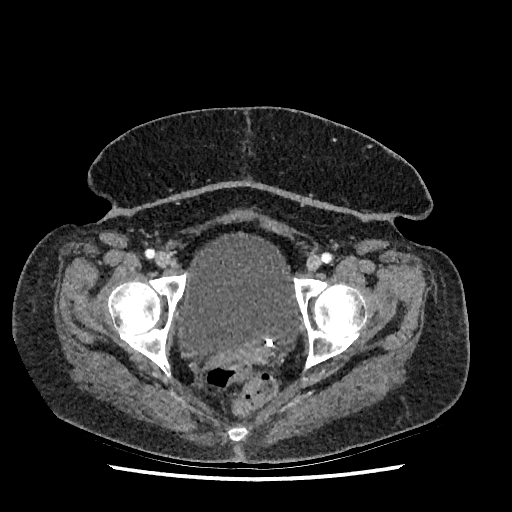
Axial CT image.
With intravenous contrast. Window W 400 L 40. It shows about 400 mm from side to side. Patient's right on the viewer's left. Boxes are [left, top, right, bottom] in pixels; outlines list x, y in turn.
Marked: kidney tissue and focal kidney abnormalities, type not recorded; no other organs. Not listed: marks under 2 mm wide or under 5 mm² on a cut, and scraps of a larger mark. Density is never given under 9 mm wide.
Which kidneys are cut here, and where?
No kidney is on this slice, which lies about 13 cm below the level of the kidneys.
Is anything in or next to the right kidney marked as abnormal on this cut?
No.
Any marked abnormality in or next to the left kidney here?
No.